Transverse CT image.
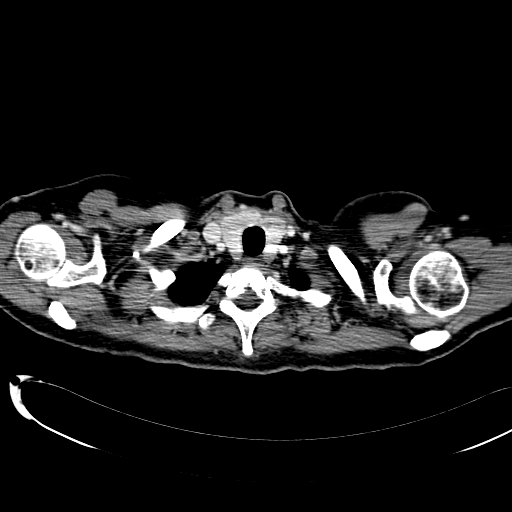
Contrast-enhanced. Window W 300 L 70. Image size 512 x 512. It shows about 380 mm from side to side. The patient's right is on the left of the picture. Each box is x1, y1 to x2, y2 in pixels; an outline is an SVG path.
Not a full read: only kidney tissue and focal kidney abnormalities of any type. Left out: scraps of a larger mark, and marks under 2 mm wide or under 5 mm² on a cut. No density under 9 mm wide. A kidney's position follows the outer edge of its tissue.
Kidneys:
This slice is about 25 cm above the level of the kidneys and shows no kidney.